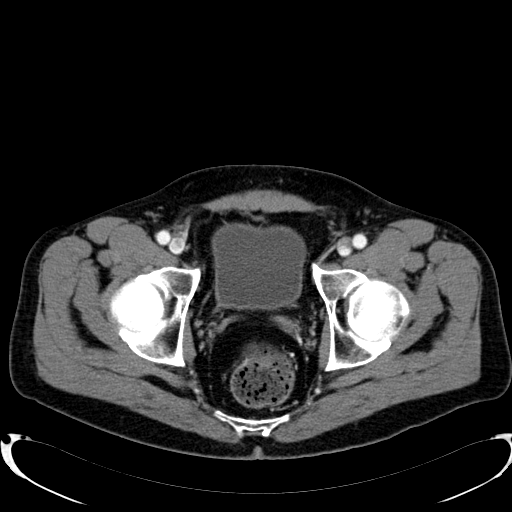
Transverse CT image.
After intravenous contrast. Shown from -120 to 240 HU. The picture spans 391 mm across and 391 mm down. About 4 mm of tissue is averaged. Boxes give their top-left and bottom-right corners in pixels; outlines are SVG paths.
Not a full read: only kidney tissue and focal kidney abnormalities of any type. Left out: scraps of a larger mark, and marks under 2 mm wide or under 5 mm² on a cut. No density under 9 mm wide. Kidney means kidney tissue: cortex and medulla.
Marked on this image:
No kidney is on this slice, which lies about 15 cm below the level of the kidney.